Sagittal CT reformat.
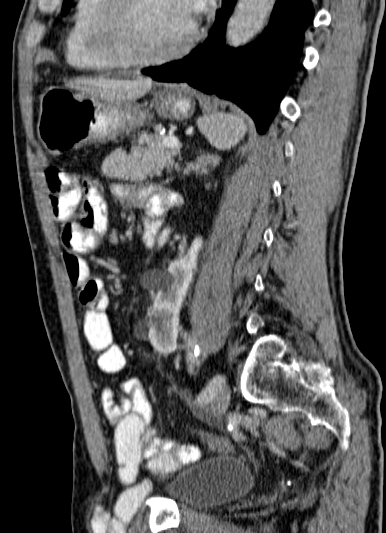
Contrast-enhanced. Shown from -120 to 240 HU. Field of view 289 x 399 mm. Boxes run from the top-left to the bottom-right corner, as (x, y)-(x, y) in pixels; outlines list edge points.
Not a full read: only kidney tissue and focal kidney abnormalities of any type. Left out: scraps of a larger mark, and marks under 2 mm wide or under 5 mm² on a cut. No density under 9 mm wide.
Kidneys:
Left kidney (147, 237)-(205, 357).
The left kidney shows no marked abnormality here.